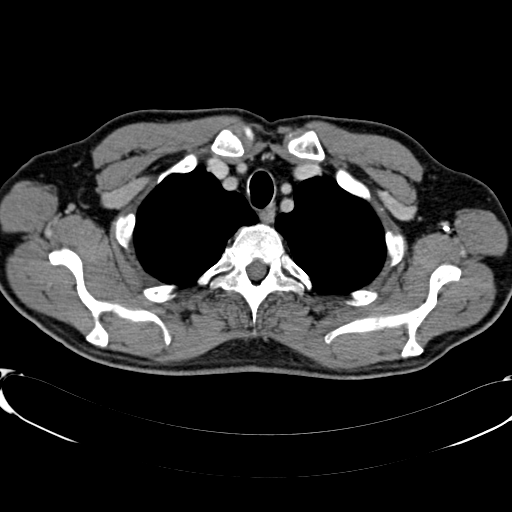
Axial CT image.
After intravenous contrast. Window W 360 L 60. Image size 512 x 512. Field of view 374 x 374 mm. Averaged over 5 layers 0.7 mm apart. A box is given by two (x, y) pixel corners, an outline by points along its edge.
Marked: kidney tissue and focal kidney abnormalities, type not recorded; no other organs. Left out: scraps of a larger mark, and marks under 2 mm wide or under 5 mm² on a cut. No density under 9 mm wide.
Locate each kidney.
No kidney is on this slice, which lies about 23 cm above the level of the kidneys.
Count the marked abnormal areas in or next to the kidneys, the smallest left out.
None.